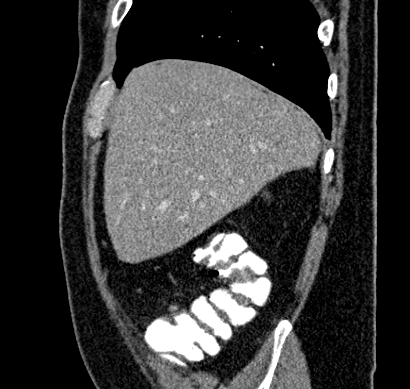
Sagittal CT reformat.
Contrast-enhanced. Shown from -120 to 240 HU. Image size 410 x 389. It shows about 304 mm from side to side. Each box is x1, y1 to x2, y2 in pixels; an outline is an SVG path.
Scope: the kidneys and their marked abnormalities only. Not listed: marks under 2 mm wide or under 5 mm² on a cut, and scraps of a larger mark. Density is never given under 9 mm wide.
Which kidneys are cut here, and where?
Right kidney tissue: x1=261 y1=192 x2=273 y2=205.
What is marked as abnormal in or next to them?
None to list on this cut.